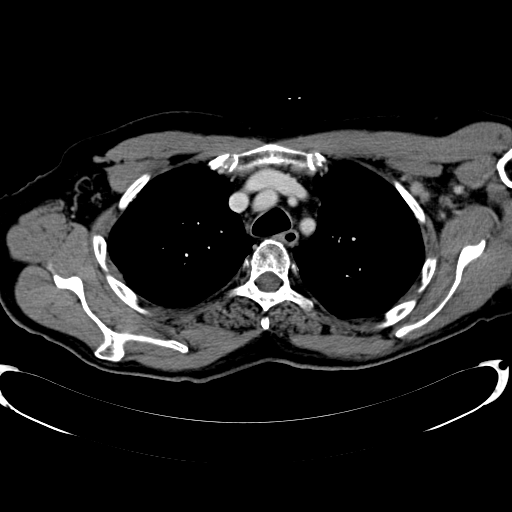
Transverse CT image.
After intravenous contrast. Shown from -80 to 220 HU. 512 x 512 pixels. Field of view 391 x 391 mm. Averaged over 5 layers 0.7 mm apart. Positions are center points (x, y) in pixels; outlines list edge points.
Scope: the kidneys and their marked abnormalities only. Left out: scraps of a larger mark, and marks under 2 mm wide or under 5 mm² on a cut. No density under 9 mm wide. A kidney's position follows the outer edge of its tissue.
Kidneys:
The slice lies above the level of the kidneys, by roughly 24 cm; no kidney tissue is cut.